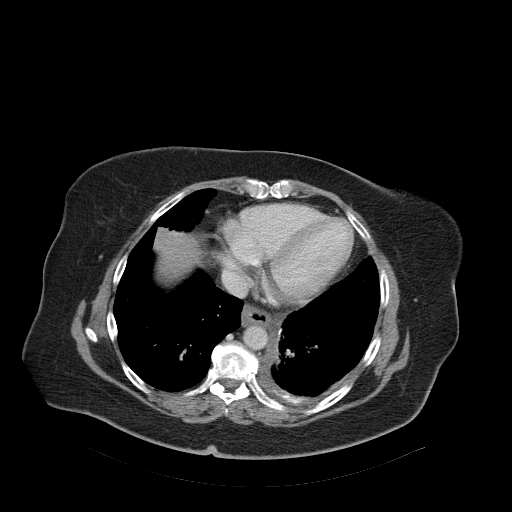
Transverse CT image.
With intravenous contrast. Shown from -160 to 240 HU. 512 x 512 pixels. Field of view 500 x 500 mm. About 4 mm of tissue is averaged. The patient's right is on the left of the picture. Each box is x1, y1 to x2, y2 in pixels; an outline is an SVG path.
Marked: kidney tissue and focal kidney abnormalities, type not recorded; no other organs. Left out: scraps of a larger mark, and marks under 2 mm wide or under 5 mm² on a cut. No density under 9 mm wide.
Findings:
No kidney is on this slice, which lies roughly 9 cm above the level of the kidneys.